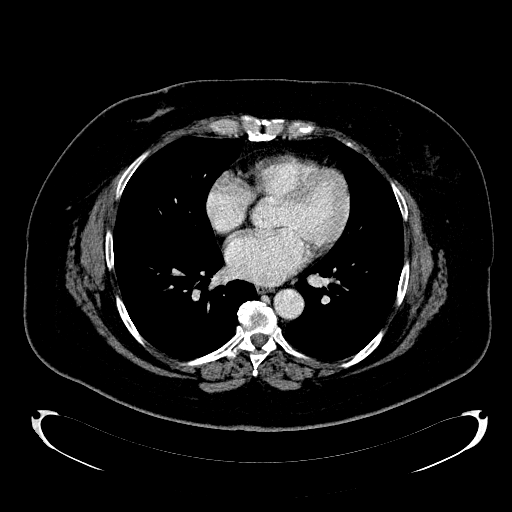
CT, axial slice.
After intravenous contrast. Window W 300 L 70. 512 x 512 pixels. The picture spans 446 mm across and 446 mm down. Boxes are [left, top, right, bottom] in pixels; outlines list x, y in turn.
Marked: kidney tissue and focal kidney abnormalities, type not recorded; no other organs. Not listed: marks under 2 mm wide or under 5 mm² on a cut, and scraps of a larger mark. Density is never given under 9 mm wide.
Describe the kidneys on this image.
The slice lies above the level of the kidneys, by about 12 cm; no kidney tissue is cut.